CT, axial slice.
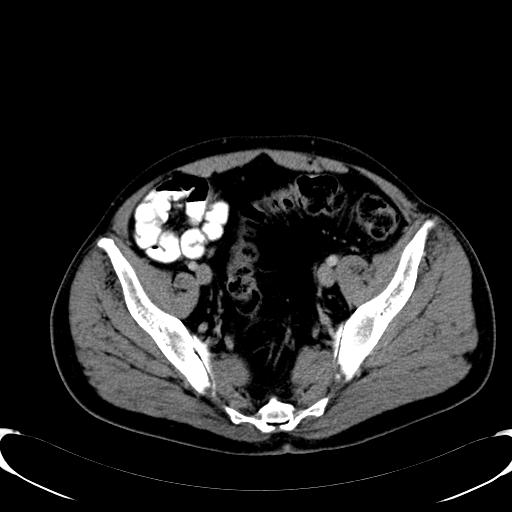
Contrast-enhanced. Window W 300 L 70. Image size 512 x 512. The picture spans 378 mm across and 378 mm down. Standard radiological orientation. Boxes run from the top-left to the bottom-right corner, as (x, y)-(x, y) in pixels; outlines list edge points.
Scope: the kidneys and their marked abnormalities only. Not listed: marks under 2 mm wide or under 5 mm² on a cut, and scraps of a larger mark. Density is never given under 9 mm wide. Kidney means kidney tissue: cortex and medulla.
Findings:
The slice lies below the level of the kidney, by roughly 9 cm; no kidney tissue is cut.